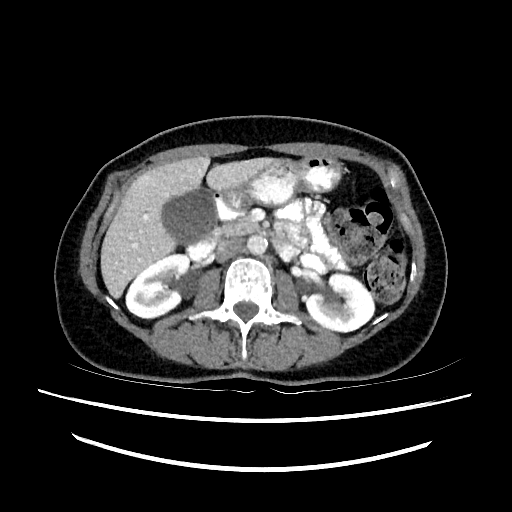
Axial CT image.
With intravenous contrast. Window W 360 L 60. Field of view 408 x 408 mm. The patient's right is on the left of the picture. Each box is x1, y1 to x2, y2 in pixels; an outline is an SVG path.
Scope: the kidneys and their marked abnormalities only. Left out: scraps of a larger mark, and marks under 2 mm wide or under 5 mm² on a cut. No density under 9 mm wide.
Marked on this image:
Right kidney x1=124 y1=252 x2=192 y2=321; the slice crosses its middle third. Left kidney tissue: x1=305 y1=273 x2=377 y2=334.
No focal abnormality is marked in either kidney on this image.